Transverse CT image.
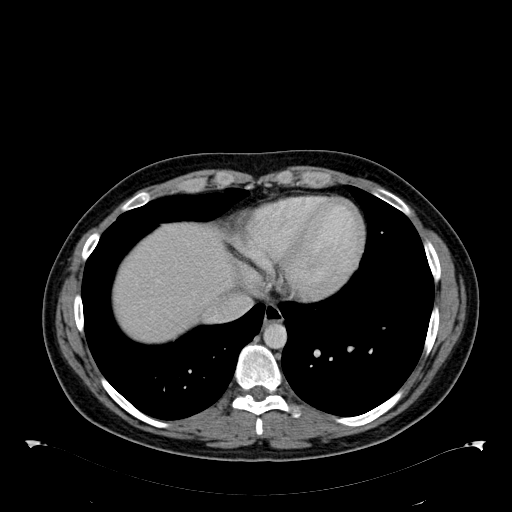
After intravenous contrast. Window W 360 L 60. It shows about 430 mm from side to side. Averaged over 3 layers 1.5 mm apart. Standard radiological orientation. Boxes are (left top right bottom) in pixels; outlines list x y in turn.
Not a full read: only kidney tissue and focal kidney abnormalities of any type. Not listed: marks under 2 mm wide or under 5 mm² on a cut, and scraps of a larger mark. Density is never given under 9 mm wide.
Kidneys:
No kidney is on this slice, which lies about 7 cm above the level of the kidneys.